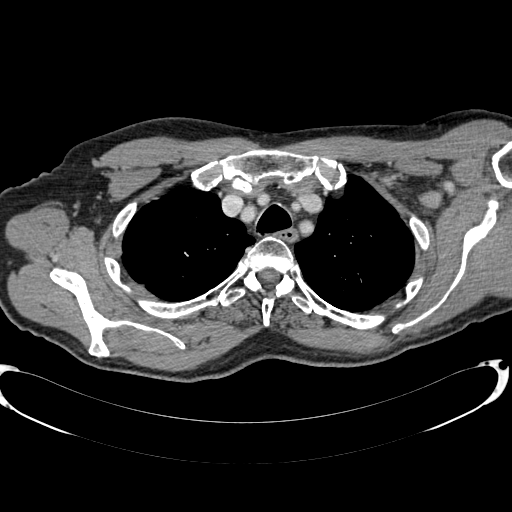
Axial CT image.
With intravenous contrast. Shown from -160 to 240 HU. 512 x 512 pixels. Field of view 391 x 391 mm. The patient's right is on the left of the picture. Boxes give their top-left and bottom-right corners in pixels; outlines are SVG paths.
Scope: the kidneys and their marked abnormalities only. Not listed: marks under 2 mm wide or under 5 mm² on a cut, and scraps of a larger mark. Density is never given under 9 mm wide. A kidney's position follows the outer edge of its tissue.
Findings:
No kidney is on this slice, which lies roughly 25 cm above the level of the kidneys.